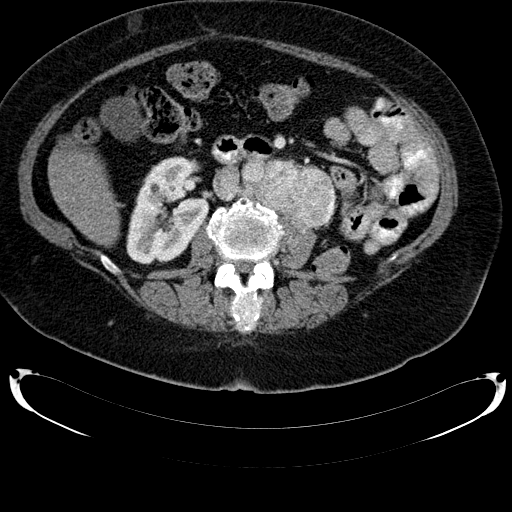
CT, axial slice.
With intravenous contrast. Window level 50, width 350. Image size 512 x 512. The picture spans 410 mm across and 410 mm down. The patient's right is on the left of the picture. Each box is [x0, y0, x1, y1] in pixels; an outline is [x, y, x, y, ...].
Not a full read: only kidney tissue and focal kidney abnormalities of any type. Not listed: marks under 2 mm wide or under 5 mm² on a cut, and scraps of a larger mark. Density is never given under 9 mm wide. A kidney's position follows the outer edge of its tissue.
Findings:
Right kidney [125, 156, 210, 266]. The left renal fossa holds no kidney.
- 8 mm lesion of the right kidney, anterior part, at [150, 181, 161, 194].